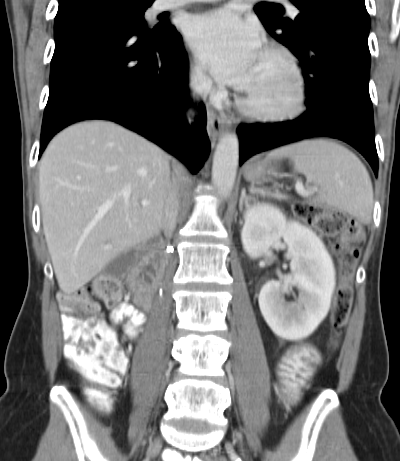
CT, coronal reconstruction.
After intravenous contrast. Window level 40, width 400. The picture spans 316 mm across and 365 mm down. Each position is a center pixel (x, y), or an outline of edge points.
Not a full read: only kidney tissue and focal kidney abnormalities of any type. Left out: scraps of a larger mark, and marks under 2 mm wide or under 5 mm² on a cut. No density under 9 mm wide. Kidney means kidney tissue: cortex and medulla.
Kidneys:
The right kidney is absent. Left kidney tissue: outline (255, 205) (271, 205) (278, 209) (289, 222) (299, 222) (313, 231) (330, 254) (335, 271) (335, 285) (331, 296) (330, 305) (328, 307) (328, 314) (323, 318) (318, 326) (308, 336) (303, 339) (287, 339) (277, 336) (273, 332) (273, 329) (266, 321) (261, 312) (259, 306) (259, 295) (261, 288) (268, 282) (277, 280) (286, 286) (291, 286) (298, 298) (299, 296) (299, 292) (295, 286) (297, 282) (294, 280) (291, 271) (290, 258) (292, 257) (288, 256) (287, 254) (289, 246) (283, 239) (281, 240) (280, 245) (275, 247) (269, 247) (253, 255) (250, 255) (243, 246) (242, 231) (244, 228) (245, 216) (247, 211).
No focal abnormality is marked in the left kidney on this image.